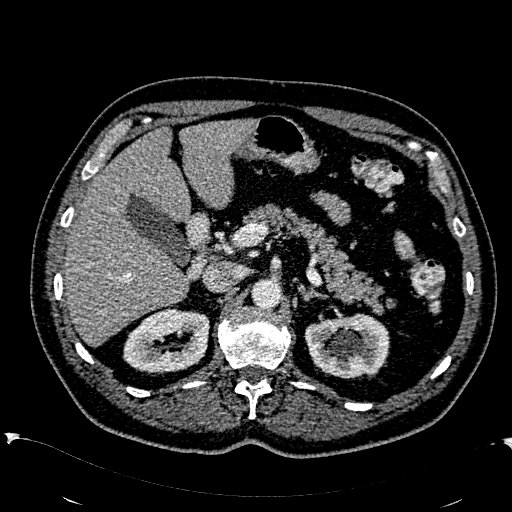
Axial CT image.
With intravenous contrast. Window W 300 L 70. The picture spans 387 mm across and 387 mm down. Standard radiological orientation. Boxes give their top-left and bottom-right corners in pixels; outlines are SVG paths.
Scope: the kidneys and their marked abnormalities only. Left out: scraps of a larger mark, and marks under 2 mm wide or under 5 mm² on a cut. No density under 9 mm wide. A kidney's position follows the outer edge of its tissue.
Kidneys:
Right kidney tissue: outline M170 309H176L184 313H200L208 318L210 322L208 344L201 360L198 363L184 369L164 371L160 373L144 372L129 365L123 357L124 345L128 336L142 321L148 317Z. Left kidney tissue: outline M358 314H365L378 320L387 329L390 337V345L388 356L386 358L384 365L378 372L374 374H366L364 376L356 378L337 377L332 374L325 373L314 363L310 355L307 342L305 340L306 329L310 325L317 324L323 320L347 319Z.
No focal lesion is recorded in either kidney on this cut.